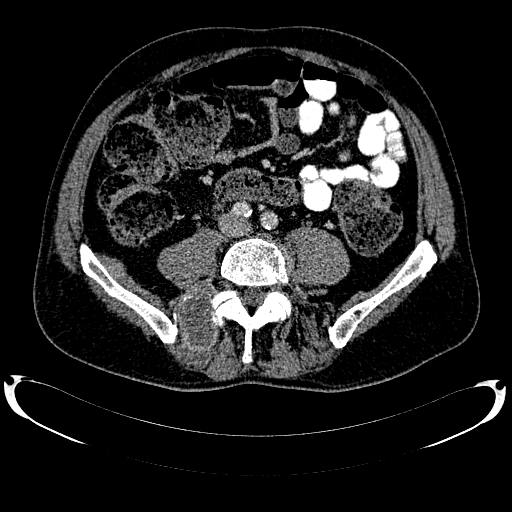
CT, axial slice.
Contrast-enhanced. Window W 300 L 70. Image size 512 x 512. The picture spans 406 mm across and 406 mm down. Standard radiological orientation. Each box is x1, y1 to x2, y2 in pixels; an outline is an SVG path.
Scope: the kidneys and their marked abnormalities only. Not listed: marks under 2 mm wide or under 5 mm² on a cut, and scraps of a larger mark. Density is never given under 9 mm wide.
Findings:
No kidney is on this slice, which lies roughly 3 cm below the level of the kidneys.